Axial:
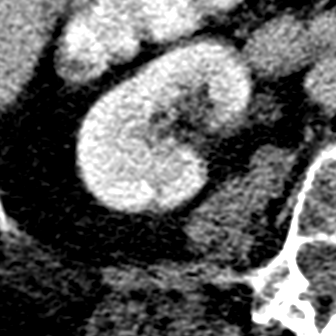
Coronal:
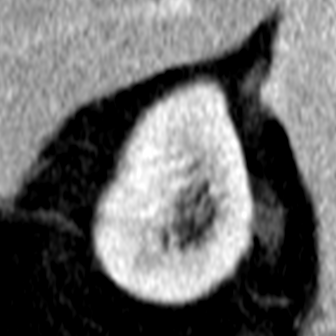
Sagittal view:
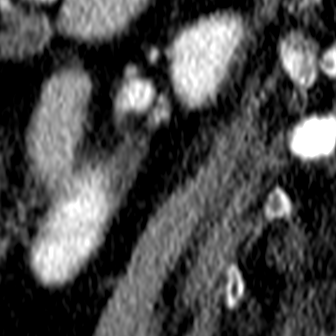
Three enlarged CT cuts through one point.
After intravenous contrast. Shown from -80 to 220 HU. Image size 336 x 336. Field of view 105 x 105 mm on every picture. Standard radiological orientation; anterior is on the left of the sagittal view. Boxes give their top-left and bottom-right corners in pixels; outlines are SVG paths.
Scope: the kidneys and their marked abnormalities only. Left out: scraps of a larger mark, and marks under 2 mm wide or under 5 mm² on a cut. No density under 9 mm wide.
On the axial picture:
Right kidney x1=74 y1=37 x2=255 y2=216, at the level of its mid portion.
No abnormality is recorded in the right kidney on this cut.
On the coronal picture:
The right renal parenchyma is at x1=92 y1=82 x2=257 y2=307.
No focal abnormality is marked in the right kidney on this image.
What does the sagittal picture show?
Right kidney tissue: in two parts, outline M92 176L103 179L110 191V203L103 225L90 253L69 277L60 283L51 282L40 273L34 259V252L46 233L49 223L60 203L72 190L77 181L88 179Z and outline M226 12L235 14L241 23L234 56L213 95L202 103L189 105L180 95L175 81V50L177 42L193 28L191 23Z.
No abnormality is recorded in the right kidney on this cut.